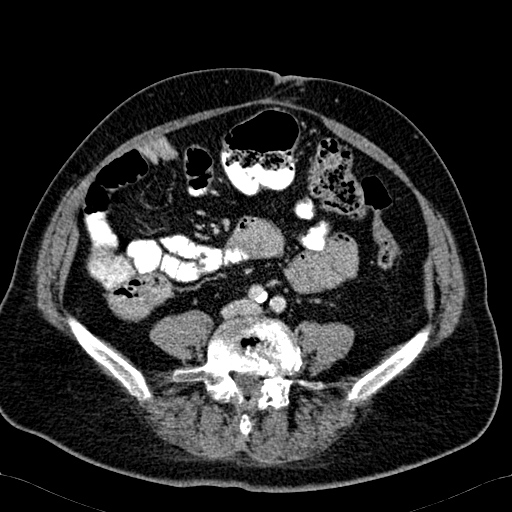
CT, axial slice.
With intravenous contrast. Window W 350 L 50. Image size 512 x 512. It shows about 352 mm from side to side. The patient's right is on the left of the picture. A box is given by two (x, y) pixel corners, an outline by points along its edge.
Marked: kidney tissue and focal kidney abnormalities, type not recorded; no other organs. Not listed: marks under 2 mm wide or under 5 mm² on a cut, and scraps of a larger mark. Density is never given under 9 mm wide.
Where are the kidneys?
This slice is roughly 3 cm below the level of the kidney and shows no kidney.
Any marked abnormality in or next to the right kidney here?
No.
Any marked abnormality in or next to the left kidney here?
No.